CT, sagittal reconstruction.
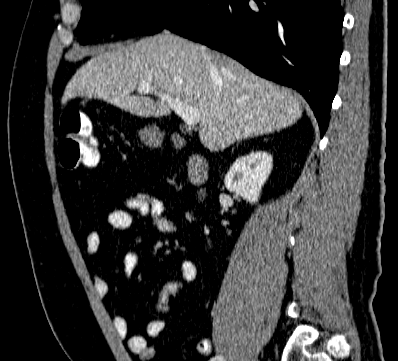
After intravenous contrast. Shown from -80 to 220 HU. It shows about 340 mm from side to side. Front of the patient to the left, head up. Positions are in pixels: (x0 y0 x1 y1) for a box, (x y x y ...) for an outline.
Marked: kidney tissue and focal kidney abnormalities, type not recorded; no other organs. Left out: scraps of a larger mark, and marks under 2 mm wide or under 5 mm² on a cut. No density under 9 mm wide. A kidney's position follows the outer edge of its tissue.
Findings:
Right kidney tissue: outline (253 151 264 151 269 153 273 166 265 178 265 182 258 193 259 196 252 202 247 202 240 195 228 191 225 188 225 178 233 163 239 158 244 158).
The right kidney shows no marked abnormality here.